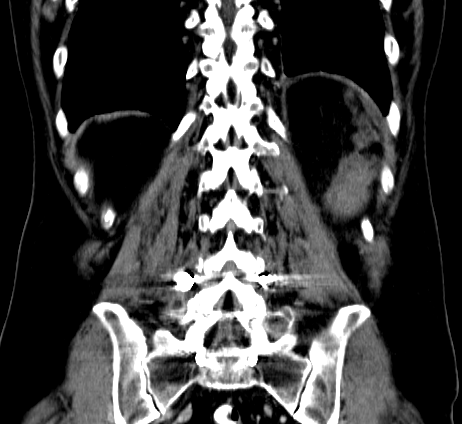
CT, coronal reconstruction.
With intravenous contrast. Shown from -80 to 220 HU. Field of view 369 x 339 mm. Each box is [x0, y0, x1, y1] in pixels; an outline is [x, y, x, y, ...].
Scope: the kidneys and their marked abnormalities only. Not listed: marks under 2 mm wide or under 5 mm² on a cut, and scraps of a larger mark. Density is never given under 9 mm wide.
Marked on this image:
The right kidney is not seen on this cut. On the left, this cut meets only the focal abnormality; it joins the kidney tissue on other slices.
56 x 36 mm focal abnormality of the left kidney, outline [363, 153, 375, 156, 376, 162, 378, 164, 378, 172, 373, 180, 373, 185, 372, 187, 367, 189, 369, 199, 368, 204, 357, 216, 347, 216, 344, 218, 336, 216, 327, 207, 326, 198, 331, 190, 330, 188, 337, 175, 339, 163, 347, 154]. Focal abnormality of the left kidney, 19 x 16 mm, at [356, 127, 380, 149].
Impression: two separate marked areas on this image; the largest, on the left, measures 56 x 36 mm.